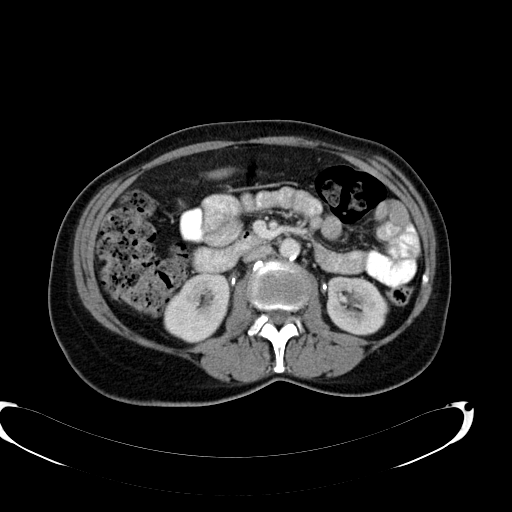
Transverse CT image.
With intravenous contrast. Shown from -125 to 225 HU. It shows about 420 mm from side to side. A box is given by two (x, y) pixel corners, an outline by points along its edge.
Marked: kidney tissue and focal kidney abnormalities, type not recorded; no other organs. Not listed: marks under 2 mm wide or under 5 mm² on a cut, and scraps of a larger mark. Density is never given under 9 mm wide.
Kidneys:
The right renal parenchyma is at (163, 271)-(231, 343); the slice crosses its lower third. The left renal parenchyma is at (325, 275)-(391, 337).
No lesion is recorded in either kidney on this cut.